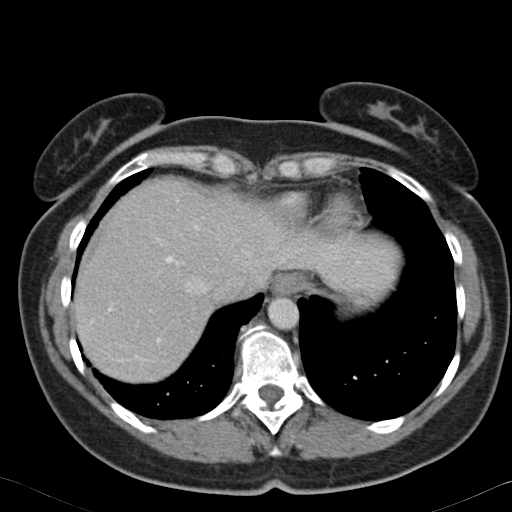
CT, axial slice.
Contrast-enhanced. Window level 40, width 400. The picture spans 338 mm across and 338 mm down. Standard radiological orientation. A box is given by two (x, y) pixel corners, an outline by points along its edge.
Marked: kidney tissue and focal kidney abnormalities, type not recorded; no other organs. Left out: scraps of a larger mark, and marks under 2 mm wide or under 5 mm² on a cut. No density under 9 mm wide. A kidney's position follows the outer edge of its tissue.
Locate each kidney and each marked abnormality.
No kidney is on this slice, which lies less than 3 cm above the level of the kidneys.